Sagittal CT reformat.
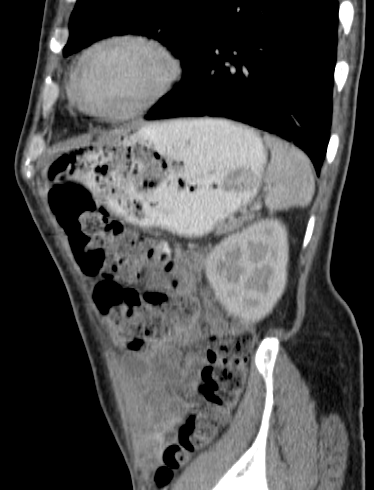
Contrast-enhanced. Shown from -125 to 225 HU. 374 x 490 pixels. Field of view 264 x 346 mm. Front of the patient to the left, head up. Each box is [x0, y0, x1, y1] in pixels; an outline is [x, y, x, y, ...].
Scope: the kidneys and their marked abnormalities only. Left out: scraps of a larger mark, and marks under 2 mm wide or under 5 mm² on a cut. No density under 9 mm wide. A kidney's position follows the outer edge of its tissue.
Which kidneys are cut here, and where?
The left renal parenchyma is at [204, 216, 291, 322].
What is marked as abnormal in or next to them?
No focal abnormality is marked in the left kidney on this image.